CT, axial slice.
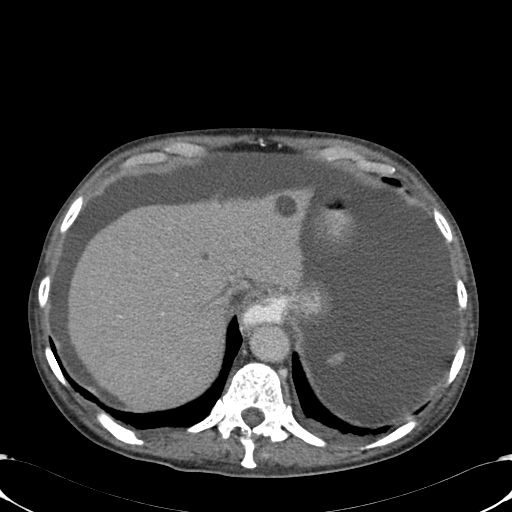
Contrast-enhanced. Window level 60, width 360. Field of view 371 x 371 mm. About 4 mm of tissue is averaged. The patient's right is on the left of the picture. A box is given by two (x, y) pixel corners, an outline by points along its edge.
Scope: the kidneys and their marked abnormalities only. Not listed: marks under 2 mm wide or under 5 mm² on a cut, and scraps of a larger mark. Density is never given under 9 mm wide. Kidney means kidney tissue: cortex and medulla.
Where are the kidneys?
The slice lies above the level of the kidneys, by roughly 7 cm; no kidney tissue is cut.
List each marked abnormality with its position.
None.